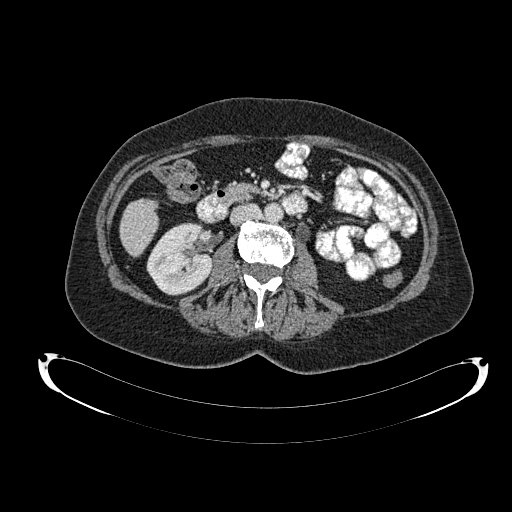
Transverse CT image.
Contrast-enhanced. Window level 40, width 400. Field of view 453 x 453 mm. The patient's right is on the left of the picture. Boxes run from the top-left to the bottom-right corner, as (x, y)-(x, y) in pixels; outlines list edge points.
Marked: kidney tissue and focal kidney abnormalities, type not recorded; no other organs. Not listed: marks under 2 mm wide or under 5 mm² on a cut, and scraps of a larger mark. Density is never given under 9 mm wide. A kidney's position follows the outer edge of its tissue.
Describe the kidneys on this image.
The right renal parenchyma is at (145, 222)-(213, 297), cut through its interpolar region. No left kidney on this image.
The right kidney shows no marked lesion here.